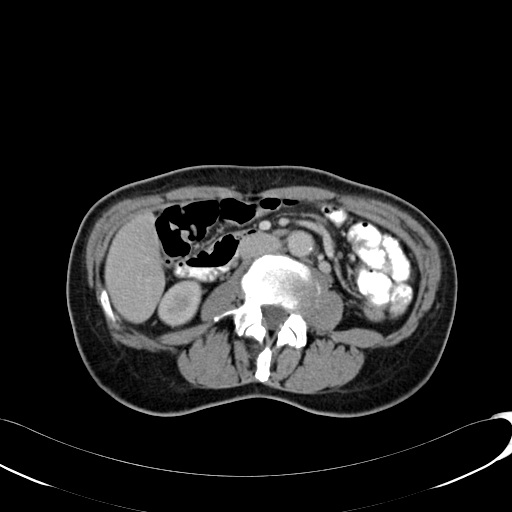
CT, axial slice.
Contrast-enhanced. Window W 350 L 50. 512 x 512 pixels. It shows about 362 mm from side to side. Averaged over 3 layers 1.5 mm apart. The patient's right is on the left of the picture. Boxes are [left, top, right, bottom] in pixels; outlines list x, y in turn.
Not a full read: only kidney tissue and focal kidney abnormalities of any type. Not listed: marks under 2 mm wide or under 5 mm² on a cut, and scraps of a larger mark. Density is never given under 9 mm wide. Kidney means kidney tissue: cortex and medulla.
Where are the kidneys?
Right kidney tissue: outline [181, 281, 197, 281, 202, 291, 201, 301, 199, 302, 199, 306, 197, 311, 195, 312, 194, 317, 187, 324, 165, 324, 161, 320, 160, 315, 158, 314, 158, 310, 160, 309, 161, 300, 163, 299, 165, 293, 171, 287, 173, 287, 175, 284, 180, 283], at the level of its lower pole. The left kidney is not seen on this cut.
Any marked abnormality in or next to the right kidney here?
No. The right kidney shows no marked lesion here.
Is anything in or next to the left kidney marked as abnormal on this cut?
No.